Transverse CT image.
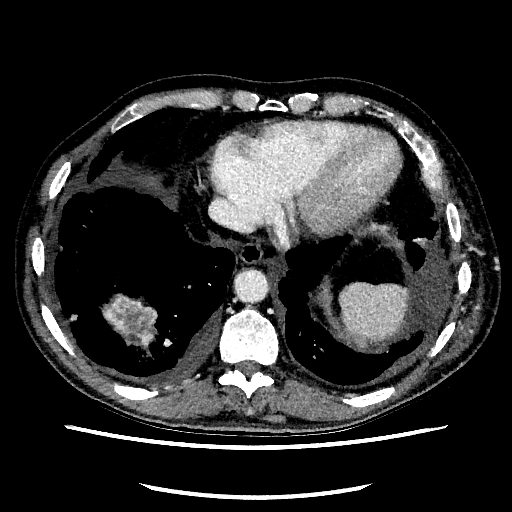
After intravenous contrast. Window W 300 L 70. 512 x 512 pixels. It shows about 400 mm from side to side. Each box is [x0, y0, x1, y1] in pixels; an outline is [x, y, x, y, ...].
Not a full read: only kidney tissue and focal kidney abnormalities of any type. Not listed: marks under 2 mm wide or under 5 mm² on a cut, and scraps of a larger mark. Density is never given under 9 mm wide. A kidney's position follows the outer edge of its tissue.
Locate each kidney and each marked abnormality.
The slice lies above the level of the kidneys, by roughly 4 cm; no kidney tissue is cut.